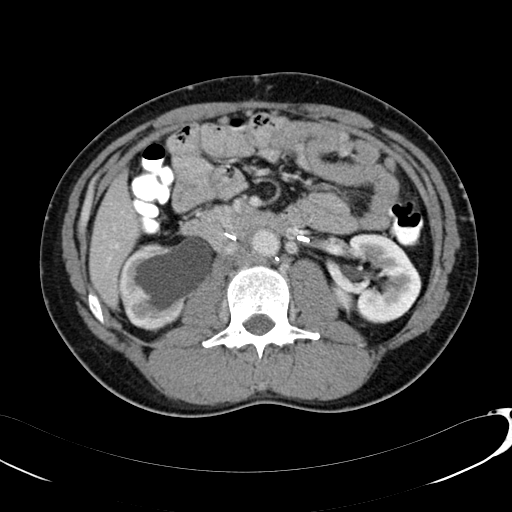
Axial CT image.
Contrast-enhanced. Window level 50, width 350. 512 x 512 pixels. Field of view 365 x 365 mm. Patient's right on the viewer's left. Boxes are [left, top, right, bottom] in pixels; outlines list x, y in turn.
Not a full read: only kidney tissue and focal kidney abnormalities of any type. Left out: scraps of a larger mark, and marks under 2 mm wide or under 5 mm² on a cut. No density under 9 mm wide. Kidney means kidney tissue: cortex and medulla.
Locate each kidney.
Right kidney tissue: outline [147, 245, 161, 246, 168, 250, 169, 254, 166, 256, 147, 259, 146, 259, 148, 261, 145, 262, 138, 271, 138, 284, 152, 299, 152, 301, 157, 305, 167, 306, 173, 300, 182, 300, 182, 312, 179, 317, 171, 324, 158, 329, 137, 327, 133, 324, 126, 314, 125, 305, 120, 293, 120, 275, 126, 262, 134, 253], cut through its middle third. Left kidney tissue: in two parts, outline [334, 286, 341, 286, 351, 296, 352, 300, 351, 309, 346, 310, 343, 307, 339, 306, 339, 304, 337, 302, 337, 298, 335, 297] and outline [361, 234, 377, 234, 378, 236, 384, 236, 393, 240, 405, 252, 408, 259, 417, 269, 418, 274, 420, 276, 421, 289, 419, 291, 417, 299, 403, 316, 395, 318, 394, 320, 385, 321, 384, 323, 377, 323, 376, 321, 368, 320, 359, 313, 358, 299, 362, 291, 381, 292, 384, 287, 384, 283, 387, 280, 385, 276, 380, 275, 379, 268, 373, 267, 371, 262, 361, 260, 360, 258, 356, 258, 352, 254, 351, 240, 353, 237, 360, 236]; the slice crosses its middle third.
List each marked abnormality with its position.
No focal lesion is recorded in either kidney on this cut.